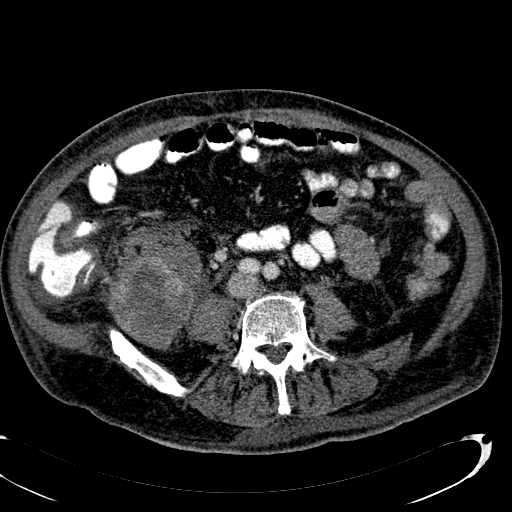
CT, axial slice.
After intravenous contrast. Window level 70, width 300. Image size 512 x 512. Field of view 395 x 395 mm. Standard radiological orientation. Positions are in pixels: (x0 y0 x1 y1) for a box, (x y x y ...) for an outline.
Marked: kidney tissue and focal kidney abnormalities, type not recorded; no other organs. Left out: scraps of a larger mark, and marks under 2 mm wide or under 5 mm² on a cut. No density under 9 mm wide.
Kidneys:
No right kidney tissue is outlined on this cut, only the focal lesion. No left kidney on this image.
The right kidney has a focal lesion of 9.7 x 7.7 cm, outline (159 224 173 224 178 226 186 238 195 243 197 250 201 253 202 267 204 270 207 271 209 278 208 292 202 304 193 312 188 323 170 342 170 346 167 350 162 350 157 347 146 344 125 333 119 327 113 316 107 310 107 296 114 277 115 269 118 264 119 258 121 257 122 242 124 235 130 230 139 229 148 225); mean about 40 HU.